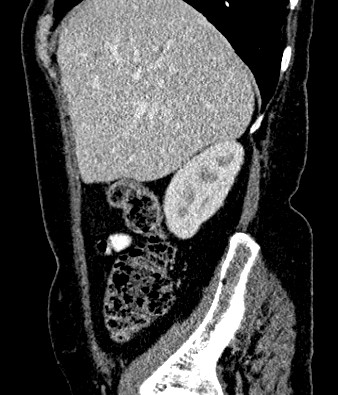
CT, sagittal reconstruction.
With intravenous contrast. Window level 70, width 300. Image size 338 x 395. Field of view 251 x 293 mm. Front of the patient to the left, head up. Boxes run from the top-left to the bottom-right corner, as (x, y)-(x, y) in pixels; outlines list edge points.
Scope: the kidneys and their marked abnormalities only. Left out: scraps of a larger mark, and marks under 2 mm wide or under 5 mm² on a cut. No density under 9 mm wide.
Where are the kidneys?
Right kidney tissue: outline (224, 141) (235, 141) (244, 148) (244, 160) (233, 180) (233, 184) (222, 201) (223, 205) (206, 221) (203, 222) (193, 235) (185, 238) (179, 237) (171, 230) (171, 228) (168, 225) (165, 213) (164, 200) (166, 198) (168, 186) (175, 174) (186, 162) (215, 143).
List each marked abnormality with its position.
- Right renal focal abnormality, at (209, 173)-(218, 181); seen only at its margin on this cut.